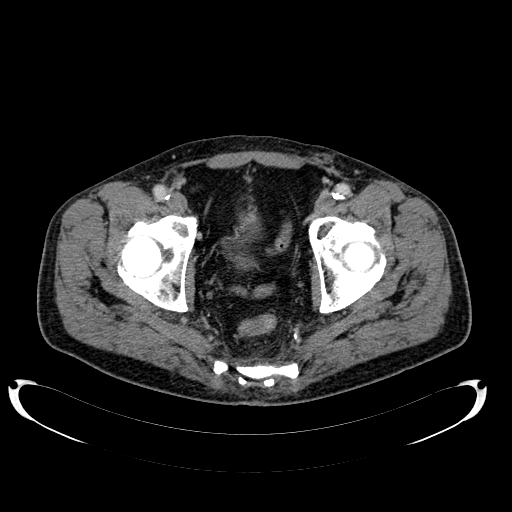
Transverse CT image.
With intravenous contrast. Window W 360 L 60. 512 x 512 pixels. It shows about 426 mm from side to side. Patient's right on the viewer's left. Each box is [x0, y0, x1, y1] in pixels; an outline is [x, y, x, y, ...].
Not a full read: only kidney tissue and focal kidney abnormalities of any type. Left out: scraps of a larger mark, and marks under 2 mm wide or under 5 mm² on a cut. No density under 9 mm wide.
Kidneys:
This slice is roughly 14 cm below the level of the kidneys and shows no kidney.